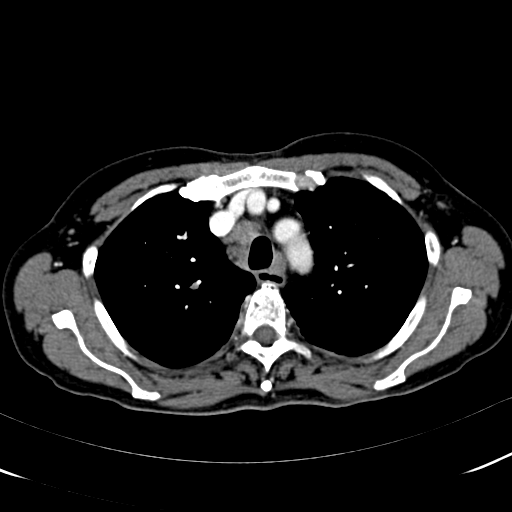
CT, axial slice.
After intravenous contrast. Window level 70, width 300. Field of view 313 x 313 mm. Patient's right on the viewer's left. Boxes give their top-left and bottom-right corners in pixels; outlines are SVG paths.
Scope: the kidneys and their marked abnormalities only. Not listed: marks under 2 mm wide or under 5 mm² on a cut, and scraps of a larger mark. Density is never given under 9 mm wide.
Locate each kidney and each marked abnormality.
This slice is about 17 cm above the level of the kidneys and shows no kidney.